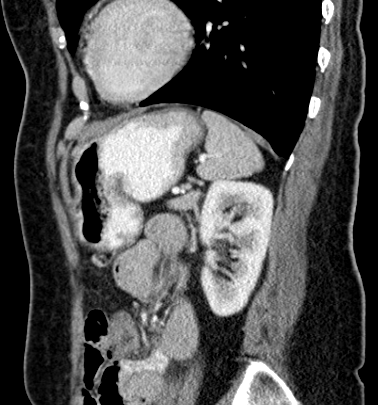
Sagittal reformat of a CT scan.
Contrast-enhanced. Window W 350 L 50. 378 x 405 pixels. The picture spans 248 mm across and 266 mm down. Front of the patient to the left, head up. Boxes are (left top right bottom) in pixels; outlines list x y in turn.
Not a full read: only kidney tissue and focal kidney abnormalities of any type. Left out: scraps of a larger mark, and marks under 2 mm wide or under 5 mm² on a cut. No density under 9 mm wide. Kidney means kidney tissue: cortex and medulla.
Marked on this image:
Left kidney (198 178 275 318).
No focal abnormality is marked in the left kidney on this image.